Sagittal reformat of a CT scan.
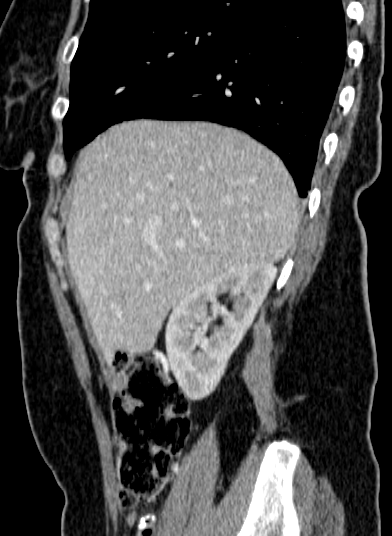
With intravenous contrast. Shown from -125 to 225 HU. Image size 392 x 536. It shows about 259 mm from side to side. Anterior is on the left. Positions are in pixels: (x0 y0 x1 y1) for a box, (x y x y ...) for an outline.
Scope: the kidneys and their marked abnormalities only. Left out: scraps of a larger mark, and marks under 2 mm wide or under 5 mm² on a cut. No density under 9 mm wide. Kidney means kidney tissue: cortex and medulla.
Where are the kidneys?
Right kidney tissue: (163 262 279 402).
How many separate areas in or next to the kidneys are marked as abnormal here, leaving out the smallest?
None.
The right kidney shows no marked abnormality here.